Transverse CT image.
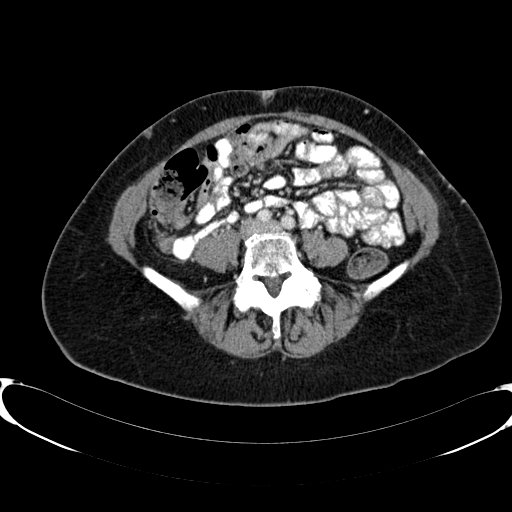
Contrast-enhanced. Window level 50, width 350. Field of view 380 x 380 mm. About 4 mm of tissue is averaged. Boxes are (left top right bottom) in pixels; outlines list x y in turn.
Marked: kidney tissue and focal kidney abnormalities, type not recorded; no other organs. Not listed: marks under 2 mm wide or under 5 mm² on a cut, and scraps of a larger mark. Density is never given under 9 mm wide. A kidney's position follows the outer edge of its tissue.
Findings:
The slice lies below the level of the kidneys, by roughly 4 cm; no kidney tissue is cut.